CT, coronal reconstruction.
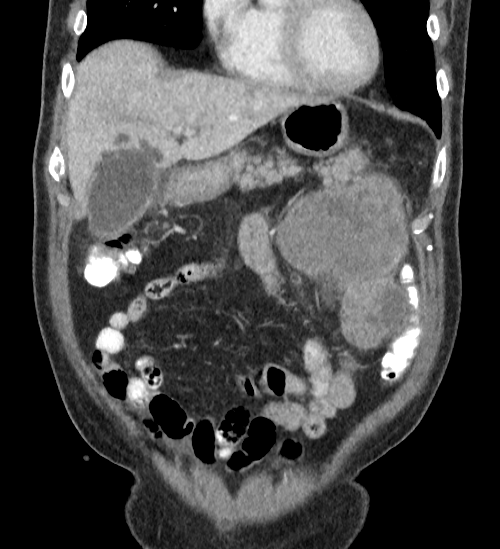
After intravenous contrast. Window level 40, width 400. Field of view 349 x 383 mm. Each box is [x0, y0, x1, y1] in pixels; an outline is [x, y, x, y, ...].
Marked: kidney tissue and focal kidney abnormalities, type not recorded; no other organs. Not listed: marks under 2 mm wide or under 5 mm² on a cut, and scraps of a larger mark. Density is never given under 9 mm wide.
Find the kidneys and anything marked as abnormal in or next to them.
The right kidney is not seen on this cut. On the left, this cut meets only the lesion; it joins the kidney tissue on other slices.
| Finding and side | Description | Size on this cut | Attenuation | Position |
|---|---|---|---|---|
| lesion, left kidney | - | 122 x 98 mm | mean about 55 HU | outline [372, 174, 378, 174, 387, 177, 392, 182, 392, 185, 403, 197, 405, 219, 407, 222, 406, 236, 408, 255, 397, 269, 397, 275, 395, 278, 397, 281, 403, 284, 405, 291, 409, 296, 408, 302, 412, 306, 412, 309, 405, 318, 406, 326, 403, 329, 402, 333, 396, 333, 384, 339, 374, 347, 364, 349, 354, 345, 346, 338, 346, 335, 342, 328, 341, 314, 336, 307, 332, 307, 328, 302, 330, 295, 337, 295, 339, 301, 333, 303, 335, 304, 340, 304, 342, 302, 346, 286, 344, 284, 337, 284, 330, 286, 322, 281, 309, 280, 305, 277, 303, 273, 298, 271, 296, 268, 292, 268, 289, 266, 279, 253, 279, 239, 277, 236, 277, 231, 281, 223, 292, 208, 305, 196, 322, 189, 324, 184, 350, 183, 357, 178] |